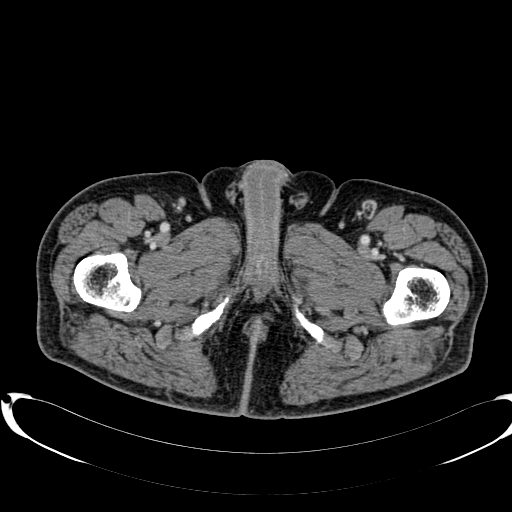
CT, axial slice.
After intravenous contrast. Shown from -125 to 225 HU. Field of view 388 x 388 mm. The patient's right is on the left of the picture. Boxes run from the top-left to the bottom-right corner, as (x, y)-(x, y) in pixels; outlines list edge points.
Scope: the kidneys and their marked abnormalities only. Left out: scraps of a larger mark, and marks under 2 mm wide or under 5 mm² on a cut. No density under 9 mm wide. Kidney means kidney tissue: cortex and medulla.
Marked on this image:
This slice is about 22 cm below the level of the kidneys and shows no kidney.